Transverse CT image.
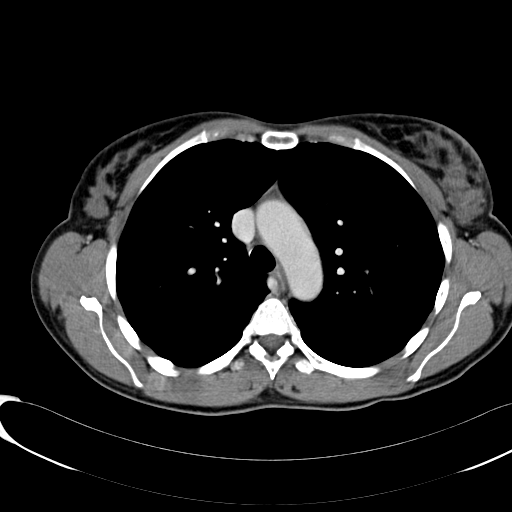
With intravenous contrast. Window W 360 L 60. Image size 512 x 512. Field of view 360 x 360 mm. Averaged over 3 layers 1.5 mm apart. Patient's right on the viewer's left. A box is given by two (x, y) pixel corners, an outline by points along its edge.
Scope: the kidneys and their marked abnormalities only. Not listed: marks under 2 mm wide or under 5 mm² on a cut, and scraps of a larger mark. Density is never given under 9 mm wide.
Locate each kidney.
This slice is roughly 16 cm above the level of the kidneys and shows no kidney.
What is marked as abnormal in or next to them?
None.